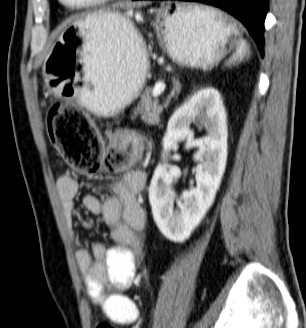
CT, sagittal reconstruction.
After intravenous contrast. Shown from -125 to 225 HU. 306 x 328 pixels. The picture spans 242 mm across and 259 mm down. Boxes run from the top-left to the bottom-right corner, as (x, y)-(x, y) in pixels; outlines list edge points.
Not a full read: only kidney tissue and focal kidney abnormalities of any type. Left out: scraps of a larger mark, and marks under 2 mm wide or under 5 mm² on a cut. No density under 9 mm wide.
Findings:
Left kidney (146, 84)-(230, 245).